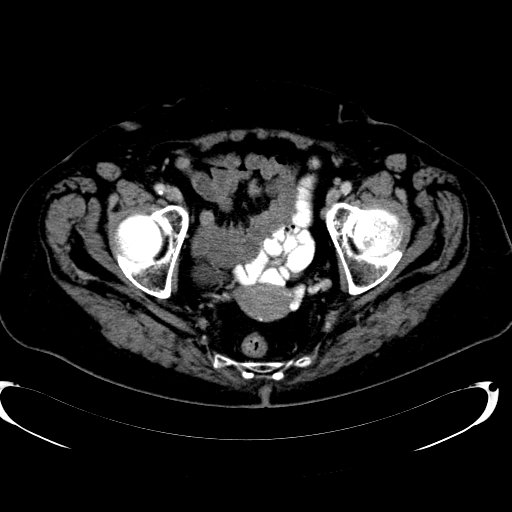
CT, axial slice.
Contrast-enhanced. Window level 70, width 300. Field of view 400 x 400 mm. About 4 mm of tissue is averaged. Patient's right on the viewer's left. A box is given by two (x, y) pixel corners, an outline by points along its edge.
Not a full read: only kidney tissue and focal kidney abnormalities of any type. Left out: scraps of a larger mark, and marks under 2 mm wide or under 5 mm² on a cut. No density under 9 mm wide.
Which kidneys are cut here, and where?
No kidney is on this slice, which lies about 12 cm below the level of the kidneys.
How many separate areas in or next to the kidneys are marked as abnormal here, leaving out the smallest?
None.